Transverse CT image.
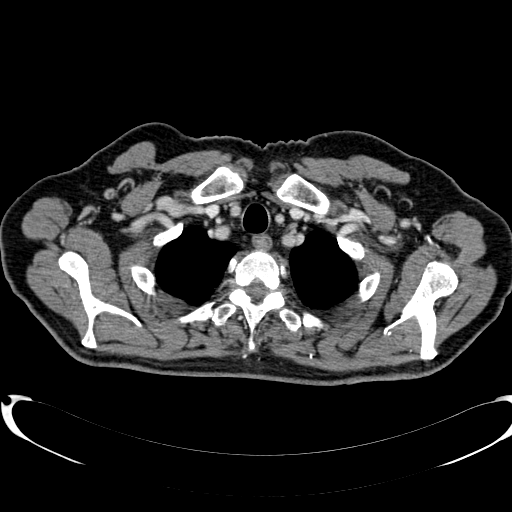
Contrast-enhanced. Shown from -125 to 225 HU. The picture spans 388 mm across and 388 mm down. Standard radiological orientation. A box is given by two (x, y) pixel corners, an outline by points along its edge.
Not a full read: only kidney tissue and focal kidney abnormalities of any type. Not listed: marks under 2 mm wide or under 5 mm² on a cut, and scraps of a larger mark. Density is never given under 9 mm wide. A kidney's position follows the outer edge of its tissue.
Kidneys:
The slice lies above the level of the kidneys, by roughly 27 cm; no kidney tissue is cut.